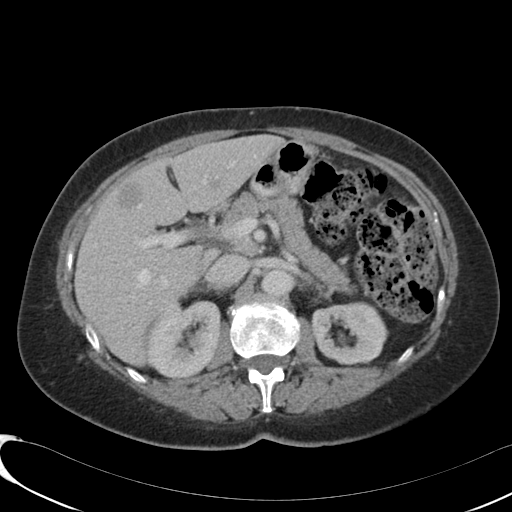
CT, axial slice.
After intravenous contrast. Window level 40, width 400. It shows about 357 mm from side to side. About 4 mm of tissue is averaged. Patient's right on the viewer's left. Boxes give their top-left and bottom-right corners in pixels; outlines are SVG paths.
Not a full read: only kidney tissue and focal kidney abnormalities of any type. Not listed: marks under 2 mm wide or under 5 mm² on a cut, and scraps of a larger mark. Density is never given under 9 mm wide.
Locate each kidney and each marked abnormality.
The right renal parenchyma is at x1=146 y1=299 x2=222 y2=379, cut through its upper third. Left kidney x1=311 y1=301 x2=389 y2=366.
No abnormality is recorded in either kidney on this cut.